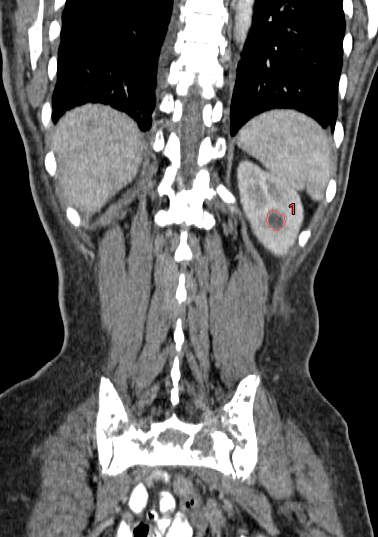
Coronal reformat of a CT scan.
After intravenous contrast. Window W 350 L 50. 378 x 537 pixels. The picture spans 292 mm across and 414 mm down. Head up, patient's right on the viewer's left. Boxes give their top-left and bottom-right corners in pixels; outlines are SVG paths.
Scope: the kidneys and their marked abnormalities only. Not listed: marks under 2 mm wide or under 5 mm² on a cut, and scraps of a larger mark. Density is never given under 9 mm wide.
No right kidney on this image. Left kidney tissue: outline M243 161H250L265 173L277 177L294 189L300 196L302 202L300 218L301 223L298 225V231L293 244L284 253H273L270 249H268L258 239L254 228L246 216L242 204L240 188L238 185V170L240 168V164Z.
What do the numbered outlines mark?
1. Lesion of the left kidney, interpolar region, 14 x 12 mm, attenuation near 10 HU, close to water in density.